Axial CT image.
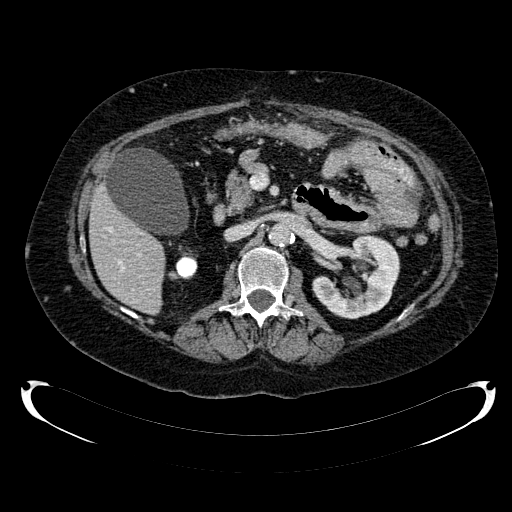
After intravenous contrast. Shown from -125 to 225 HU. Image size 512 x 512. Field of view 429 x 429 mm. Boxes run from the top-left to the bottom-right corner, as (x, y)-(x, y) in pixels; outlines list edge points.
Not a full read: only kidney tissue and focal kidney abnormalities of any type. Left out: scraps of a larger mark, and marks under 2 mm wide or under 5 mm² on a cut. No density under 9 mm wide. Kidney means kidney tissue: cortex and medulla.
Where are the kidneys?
The right renal fossa holds no kidney. Left kidney tissue: outline (360, 236) (375, 236) (376, 238) (380, 238) (390, 243) (391, 246) (395, 249) (397, 256) (399, 257) (400, 269) (399, 274) (397, 275) (393, 291) (391, 292) (390, 300) (382, 309) (370, 315) (360, 316) (357, 319) (348, 319) (335, 315) (325, 306) (323, 306) (314, 294) (313, 280) (319, 276) (328, 277) (334, 283) (335, 287) (339, 290) (341, 295) (346, 298) (353, 298) (364, 294) (368, 290) (369, 277) (372, 272) (376, 269) (376, 260) (371, 255) (354, 255) (356, 252) (354, 251) (352, 246) (353, 241) (359, 238); the slice crosses its mid portion.
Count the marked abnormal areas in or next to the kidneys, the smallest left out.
Two.
- Marked area at the sinus of the left kidney, at (339, 271)-(361, 293); as with every area marked in the sinus, lesion and collecting system are not told apart; average density -5 HU, hypodense to the adjacent parenchyma (70 HU).
- Area marked in the left renal sinus, at (352, 259)-(372, 272); attenuation near 10 HU, hypodense to the adjacent parenchyma (115 HU).